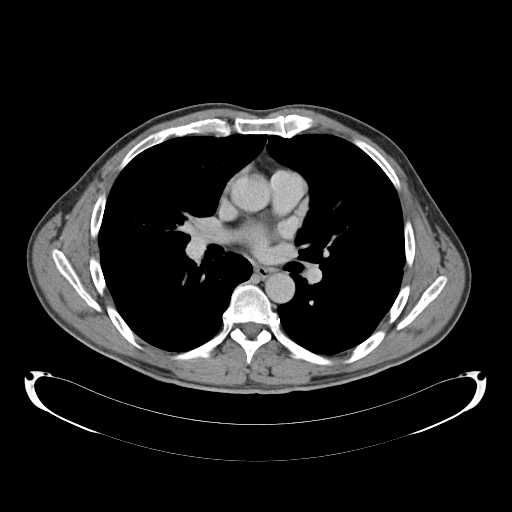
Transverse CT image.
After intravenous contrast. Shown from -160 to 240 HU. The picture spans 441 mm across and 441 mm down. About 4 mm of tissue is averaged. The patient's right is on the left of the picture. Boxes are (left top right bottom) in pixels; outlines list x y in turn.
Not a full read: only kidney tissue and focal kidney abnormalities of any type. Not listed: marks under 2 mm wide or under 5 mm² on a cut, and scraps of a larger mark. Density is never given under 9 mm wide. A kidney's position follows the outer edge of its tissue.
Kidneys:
The slice lies above the level of the kidneys, by about 15 cm; no kidney tissue is cut.